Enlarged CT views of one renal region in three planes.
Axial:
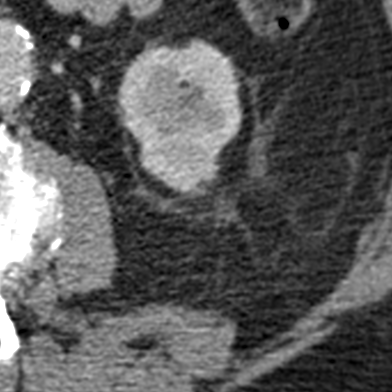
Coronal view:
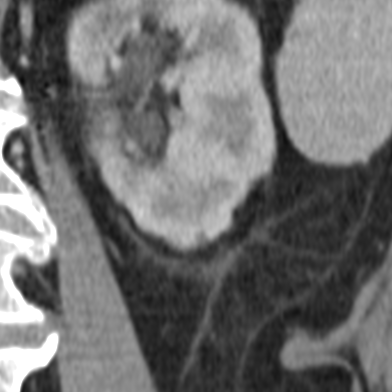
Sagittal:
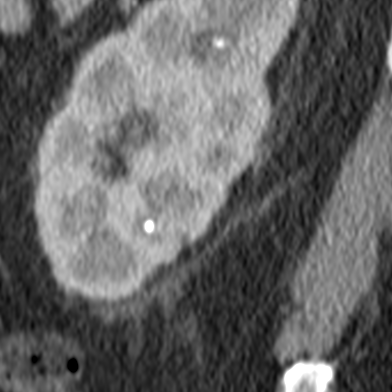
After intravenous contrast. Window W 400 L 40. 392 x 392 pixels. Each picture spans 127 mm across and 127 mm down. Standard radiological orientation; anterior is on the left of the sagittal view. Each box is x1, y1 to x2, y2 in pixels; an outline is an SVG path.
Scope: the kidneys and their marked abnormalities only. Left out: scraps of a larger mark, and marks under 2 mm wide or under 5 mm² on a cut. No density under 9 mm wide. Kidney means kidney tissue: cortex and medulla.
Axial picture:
The left renal parenchyma is at x1=114 y1=37 x2=246 y2=198, cut through its lower third.
6 x 6 mm focal lesion of the left kidney, posterior part, at x1=195 y1=178 x2=218 y2=198.
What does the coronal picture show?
The left renal parenchyma is at x1=62 y1=0 x2=280 y2=255.
The left kidney has a focal lesion of 6 x 4 mm, medial part, at x1=65 y1=78 x2=83 y2=102. The left kidney has a focal lesion of 7 x 6 mm, lower third, at x1=191 y1=229 x2=216 y2=252.
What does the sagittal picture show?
Left kidney x1=32 y1=0 x2=303 y2=306.
8 x 6 mm focal lesion of the left kidney, posterior lower third, at x1=175 y1=229 x2=200 y2=252.
The focal lesion at x1=195 y1=178 x2=218 y2=198 (axial), x1=191 y1=229 x2=216 y2=252 (coronal) and x1=175 y1=229 x2=200 y2=252 (sagittal) is one and the same: left kidney, posterior lower third, transverse 7 mm, AP 7 mm, craniocaudal 6 mm.